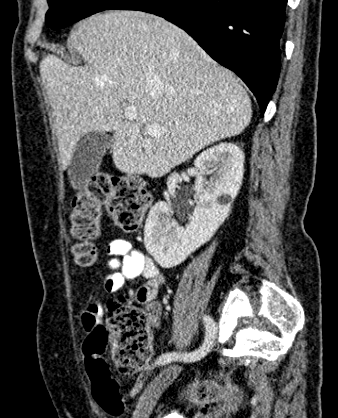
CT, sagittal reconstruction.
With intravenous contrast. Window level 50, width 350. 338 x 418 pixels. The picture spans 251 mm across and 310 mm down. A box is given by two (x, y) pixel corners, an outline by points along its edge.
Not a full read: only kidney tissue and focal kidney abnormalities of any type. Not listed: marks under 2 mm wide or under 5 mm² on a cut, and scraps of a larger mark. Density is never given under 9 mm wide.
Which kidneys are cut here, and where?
Right kidney tissue: outline (220, 142) (236, 143) (240, 146) (244, 153) (244, 174) (243, 179) (241, 181) (239, 192) (235, 198) (231, 198) (226, 194) (223, 194) (217, 199) (217, 201) (220, 204) (230, 204) (230, 208) (228, 214) (216, 232) (207, 241) (198, 246) (181, 264) (177, 266) (172, 266) (170, 268) (164, 268) (155, 261) (144, 244) (144, 230) (147, 217) (156, 203) (161, 201) (169, 201) (171, 203) (172, 224) (174, 226) (176, 223) (183, 228) (187, 225) (193, 215) (194, 208) (197, 204) (195, 202) (195, 194) (197, 192) (195, 190) (195, 184) (197, 182) (197, 172) (193, 170) (194, 161) (202, 152).
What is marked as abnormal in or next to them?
The right kidney has a focal abnormality of 11 by 9 mm, posterior part, at (216, 193)-(233, 206).